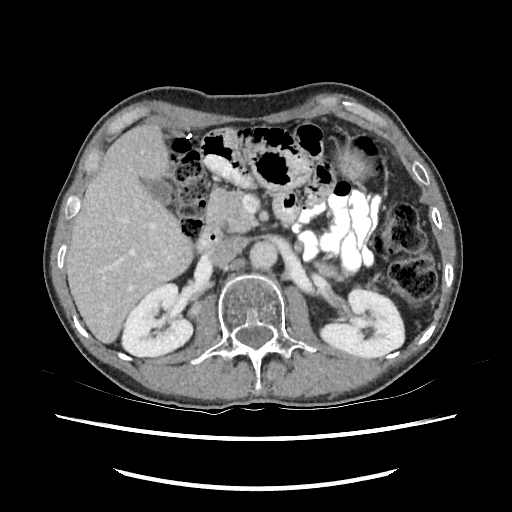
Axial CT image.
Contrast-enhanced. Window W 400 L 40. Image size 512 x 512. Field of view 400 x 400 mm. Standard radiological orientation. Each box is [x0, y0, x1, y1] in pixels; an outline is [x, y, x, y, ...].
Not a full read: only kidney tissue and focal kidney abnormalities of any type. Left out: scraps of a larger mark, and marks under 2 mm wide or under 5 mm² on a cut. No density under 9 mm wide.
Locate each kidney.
Right kidney tissue: in two parts, outline [170, 284, 176, 287, 177, 299, 174, 304, 169, 308, 166, 308, 161, 302, 160, 304, 159, 308, 152, 318, 154, 326, 153, 328, 158, 332, 167, 333, 176, 320, 184, 319, 192, 325, 191, 338, 185, 344, 166, 355, 154, 357, 135, 357, 134, 355, 129, 353, 127, 349, 123, 347, 122, 343, 127, 321, 135, 311, 136, 307, 142, 302, 145, 297, 150, 295, 157, 288] and [188, 300, 202, 319]; the slice crosses its mid portion. Left kidney tissue: [320, 286, 406, 360], at the level of its mid portion.
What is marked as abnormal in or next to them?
No abnormality is recorded in either kidney on this cut.